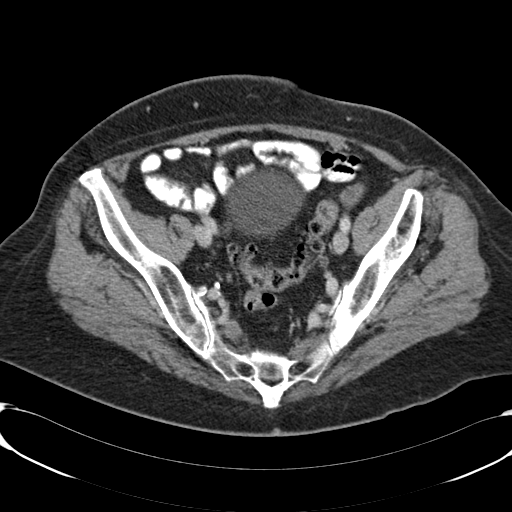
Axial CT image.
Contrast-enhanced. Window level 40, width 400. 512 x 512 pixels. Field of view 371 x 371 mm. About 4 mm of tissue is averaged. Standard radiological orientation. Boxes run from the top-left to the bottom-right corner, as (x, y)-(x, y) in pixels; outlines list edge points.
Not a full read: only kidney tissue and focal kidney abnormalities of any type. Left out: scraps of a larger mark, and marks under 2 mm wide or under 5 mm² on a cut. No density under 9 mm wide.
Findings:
The slice lies below the level of the kidneys, by about 10 cm; no kidney tissue is cut.